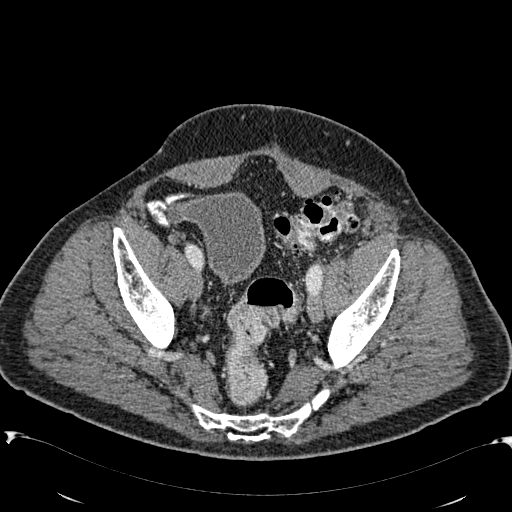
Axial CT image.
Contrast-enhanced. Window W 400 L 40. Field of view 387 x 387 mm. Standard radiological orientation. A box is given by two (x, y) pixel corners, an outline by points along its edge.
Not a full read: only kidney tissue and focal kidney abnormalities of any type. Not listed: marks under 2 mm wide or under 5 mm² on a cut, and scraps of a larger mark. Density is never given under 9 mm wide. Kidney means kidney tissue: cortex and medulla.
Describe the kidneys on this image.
The slice lies below the level of the kidneys, by about 13 cm; no kidney tissue is cut.